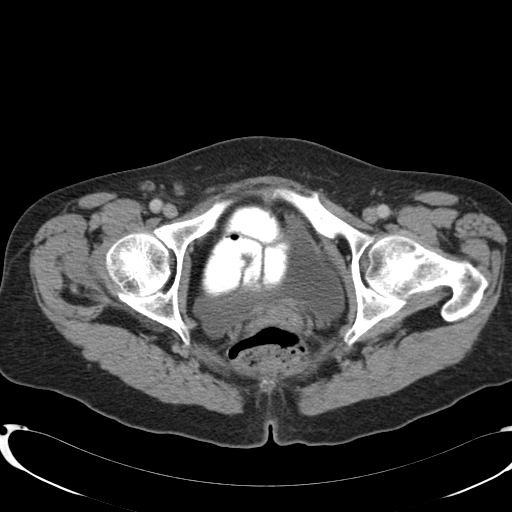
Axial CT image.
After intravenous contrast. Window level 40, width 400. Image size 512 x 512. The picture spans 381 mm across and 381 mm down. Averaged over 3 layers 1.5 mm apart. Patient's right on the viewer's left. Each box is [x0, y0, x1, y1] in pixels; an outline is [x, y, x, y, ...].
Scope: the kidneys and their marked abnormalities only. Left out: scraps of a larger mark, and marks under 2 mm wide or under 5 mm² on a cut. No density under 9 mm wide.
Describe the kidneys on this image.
No kidney is on this slice, which lies roughly 16 cm below the level of the kidneys.